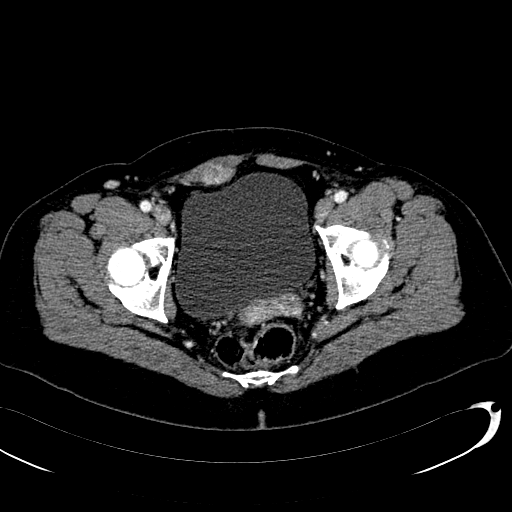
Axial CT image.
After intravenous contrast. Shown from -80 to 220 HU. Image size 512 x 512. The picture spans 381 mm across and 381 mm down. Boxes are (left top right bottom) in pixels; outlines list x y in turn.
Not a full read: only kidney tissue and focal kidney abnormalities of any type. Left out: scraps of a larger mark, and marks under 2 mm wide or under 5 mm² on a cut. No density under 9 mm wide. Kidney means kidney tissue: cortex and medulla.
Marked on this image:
This slice is about 13 cm below the level of the kidneys and shows no kidney.